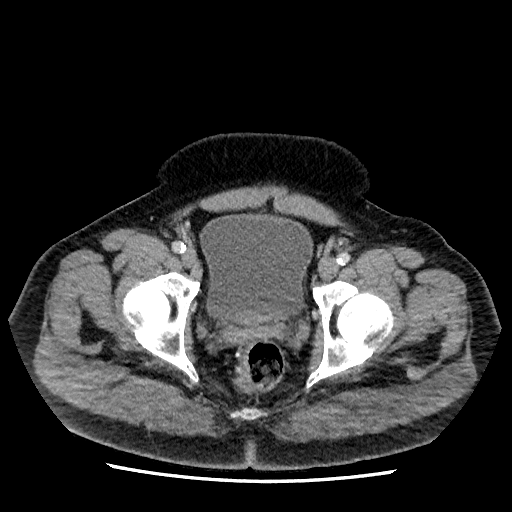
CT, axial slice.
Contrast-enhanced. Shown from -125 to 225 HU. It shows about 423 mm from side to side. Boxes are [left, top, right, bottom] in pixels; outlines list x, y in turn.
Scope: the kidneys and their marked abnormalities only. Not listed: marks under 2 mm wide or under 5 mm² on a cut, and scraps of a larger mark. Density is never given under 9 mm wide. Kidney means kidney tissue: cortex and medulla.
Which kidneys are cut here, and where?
No kidney is on this slice, which lies roughly 13 cm below the level of the kidneys.
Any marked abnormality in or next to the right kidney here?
No.
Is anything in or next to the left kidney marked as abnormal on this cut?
No.